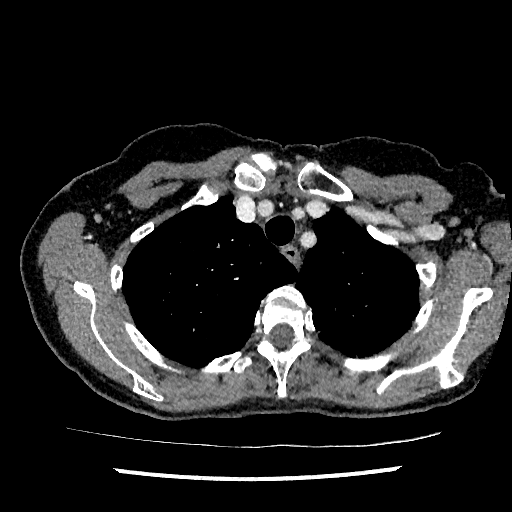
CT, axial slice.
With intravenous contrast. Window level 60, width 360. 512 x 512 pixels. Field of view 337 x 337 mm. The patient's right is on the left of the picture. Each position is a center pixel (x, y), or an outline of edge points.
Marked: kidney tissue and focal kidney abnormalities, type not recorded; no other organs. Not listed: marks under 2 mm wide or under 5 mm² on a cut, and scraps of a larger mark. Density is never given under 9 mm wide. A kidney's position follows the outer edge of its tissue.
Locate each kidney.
This slice is about 23 cm above the level of the kidneys and shows no kidney.
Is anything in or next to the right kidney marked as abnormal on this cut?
No.
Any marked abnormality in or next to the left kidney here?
No.